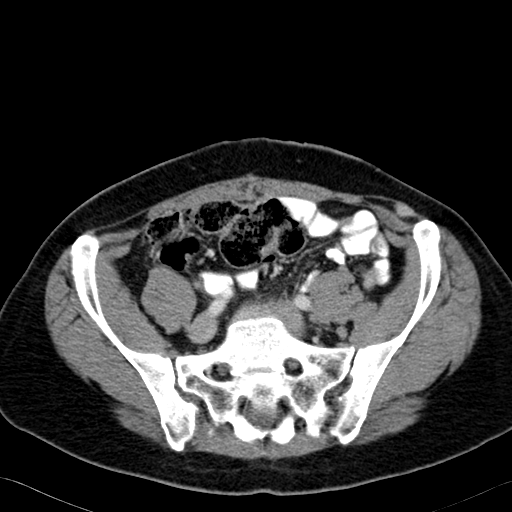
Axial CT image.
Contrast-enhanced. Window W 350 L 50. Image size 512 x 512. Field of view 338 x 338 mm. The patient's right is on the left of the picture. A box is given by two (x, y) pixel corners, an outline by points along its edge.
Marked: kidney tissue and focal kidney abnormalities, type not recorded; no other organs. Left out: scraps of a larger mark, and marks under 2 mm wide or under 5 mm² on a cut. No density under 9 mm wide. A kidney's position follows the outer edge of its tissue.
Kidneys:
The slice lies below the level of the kidneys, by roughly 6 cm; no kidney tissue is cut.